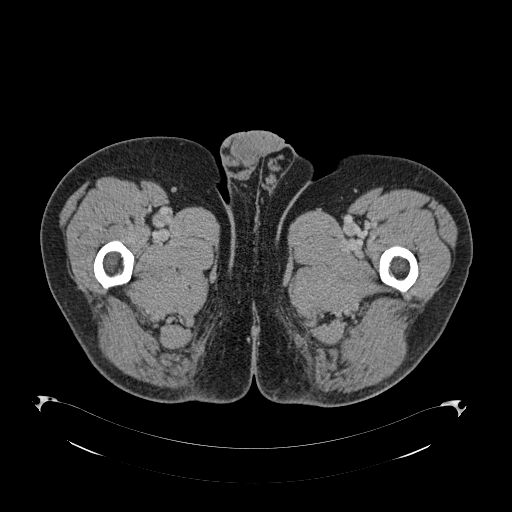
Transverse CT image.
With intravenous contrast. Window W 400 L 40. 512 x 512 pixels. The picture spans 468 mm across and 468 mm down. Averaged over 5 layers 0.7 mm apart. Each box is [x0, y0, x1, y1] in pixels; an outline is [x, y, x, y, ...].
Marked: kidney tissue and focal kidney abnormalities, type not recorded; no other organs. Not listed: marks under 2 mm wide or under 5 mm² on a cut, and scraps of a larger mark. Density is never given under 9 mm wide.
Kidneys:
No kidney is on this slice, which lies about 31 cm below the level of the kidneys.